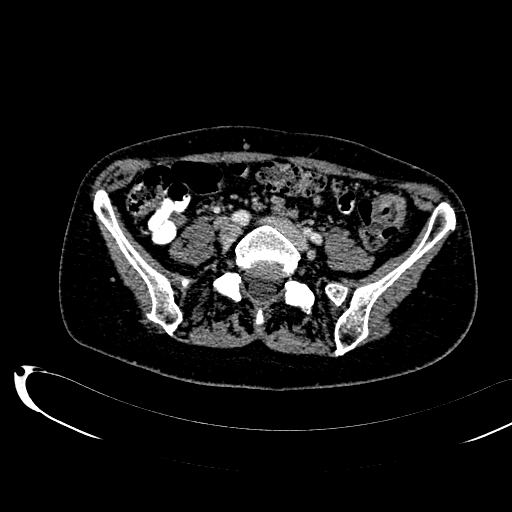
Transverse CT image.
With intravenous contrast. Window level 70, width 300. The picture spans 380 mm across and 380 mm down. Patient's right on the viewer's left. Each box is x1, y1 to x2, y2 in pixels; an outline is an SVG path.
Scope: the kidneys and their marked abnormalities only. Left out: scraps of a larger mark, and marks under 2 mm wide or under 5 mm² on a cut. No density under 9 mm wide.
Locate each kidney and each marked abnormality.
The slice lies below the level of the kidneys, by about 7 cm; no kidney tissue is cut.